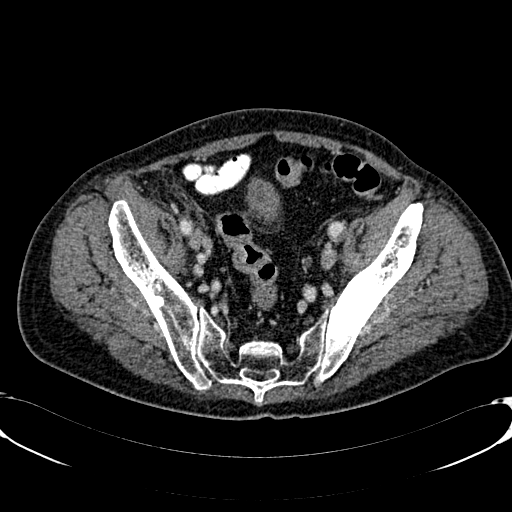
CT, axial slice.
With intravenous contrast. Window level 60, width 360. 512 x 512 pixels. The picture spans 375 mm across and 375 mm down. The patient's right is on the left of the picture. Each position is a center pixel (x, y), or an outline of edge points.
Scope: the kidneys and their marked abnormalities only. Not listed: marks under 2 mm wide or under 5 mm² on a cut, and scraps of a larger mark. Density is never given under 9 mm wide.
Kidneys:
No kidney is on this slice, which lies about 12 cm below the level of the kidneys.